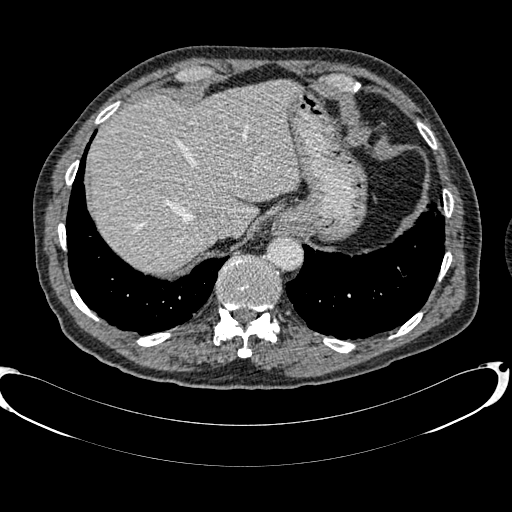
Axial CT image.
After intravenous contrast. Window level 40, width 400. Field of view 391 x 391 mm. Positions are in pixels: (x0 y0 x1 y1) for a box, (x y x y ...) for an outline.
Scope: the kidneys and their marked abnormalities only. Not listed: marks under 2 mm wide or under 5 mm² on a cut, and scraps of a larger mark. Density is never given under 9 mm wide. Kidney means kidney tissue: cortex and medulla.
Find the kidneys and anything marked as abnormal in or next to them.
No kidney is on this slice, which lies about 3 cm above the level of the kidneys.